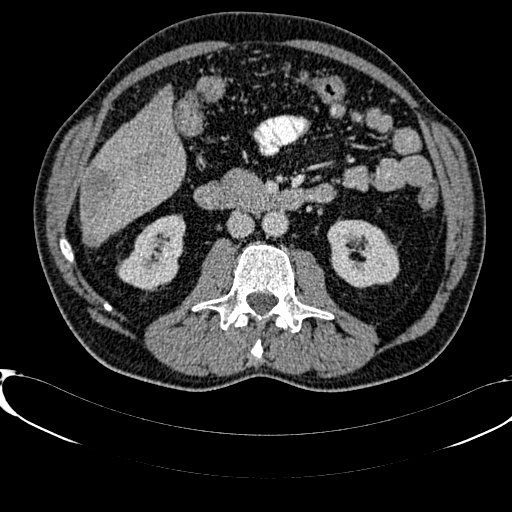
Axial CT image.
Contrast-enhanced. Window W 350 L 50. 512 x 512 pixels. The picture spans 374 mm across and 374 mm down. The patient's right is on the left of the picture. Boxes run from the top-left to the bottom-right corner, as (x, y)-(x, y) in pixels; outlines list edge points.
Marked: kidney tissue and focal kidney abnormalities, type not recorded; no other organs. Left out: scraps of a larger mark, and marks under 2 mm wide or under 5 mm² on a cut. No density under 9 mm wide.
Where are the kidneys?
Right kidney tissue: outline (171, 215) (180, 215) (178, 217) (185, 222) (186, 226) (185, 235) (183, 236) (183, 252) (178, 260) (178, 271) (175, 278) (167, 284) (159, 285) (154, 290) (141, 289) (140, 287) (131, 285) (130, 283) (123, 281) (122, 276) (119, 275) (120, 266) (133, 250) (138, 235) (146, 227) (150, 226) (156, 220); the slice crosses its lower pole. Left kidney tissue: outline (338, 220) (363, 220) (364, 222) (370, 223) (371, 225) (378, 227) (382, 231) (387, 241) (392, 246) (393, 251) (396, 253) (400, 268) (397, 277) (393, 281) (389, 283) (383, 283) (382, 285) (356, 287) (350, 285) (337, 274) (337, 272) (334, 270) (333, 265) (331, 264) (331, 246) (327, 234) (329, 233) (330, 227), at the level of its lower pole.
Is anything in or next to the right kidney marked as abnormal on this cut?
No. No focal abnormality is marked in the right kidney on this image.
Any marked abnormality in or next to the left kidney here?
No. The left kidney shows no marked lesion here.